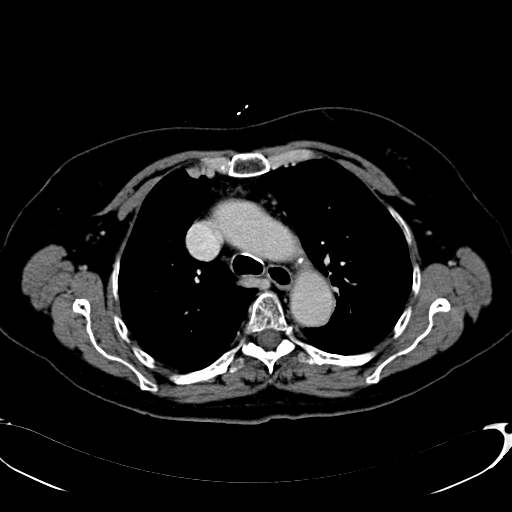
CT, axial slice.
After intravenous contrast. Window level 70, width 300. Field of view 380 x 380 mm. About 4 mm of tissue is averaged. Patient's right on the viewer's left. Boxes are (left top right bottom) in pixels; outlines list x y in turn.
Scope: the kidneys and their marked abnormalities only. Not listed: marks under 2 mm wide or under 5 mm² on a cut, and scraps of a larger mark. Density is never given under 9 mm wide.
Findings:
No kidney is on this slice, which lies roughly 19 cm above the level of the kidneys.